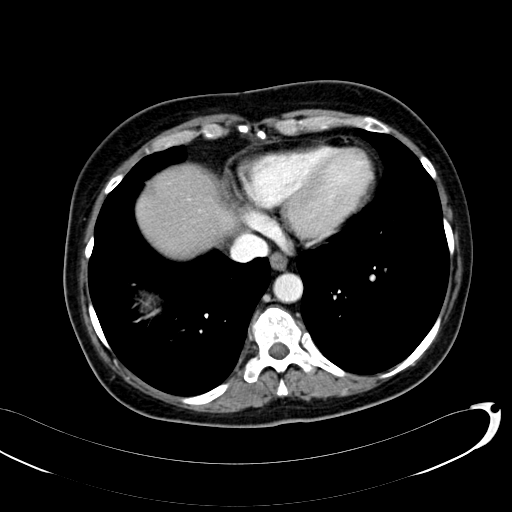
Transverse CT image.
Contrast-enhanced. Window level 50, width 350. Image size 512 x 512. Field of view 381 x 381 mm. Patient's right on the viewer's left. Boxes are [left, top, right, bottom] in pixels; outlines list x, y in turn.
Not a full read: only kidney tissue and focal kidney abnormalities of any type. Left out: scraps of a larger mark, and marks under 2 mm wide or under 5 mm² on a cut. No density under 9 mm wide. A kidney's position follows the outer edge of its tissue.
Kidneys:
No kidney is on this slice, which lies roughly 8 cm above the level of the kidneys.